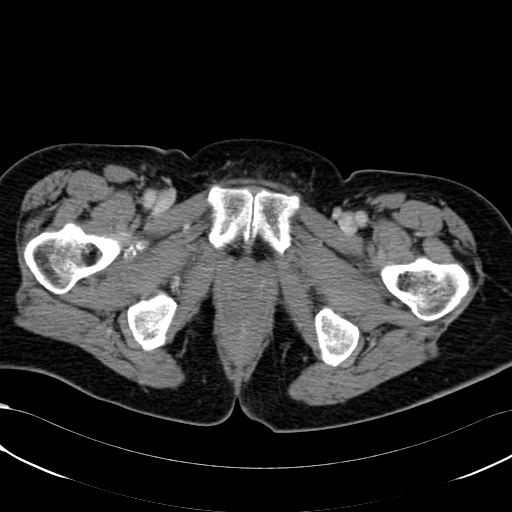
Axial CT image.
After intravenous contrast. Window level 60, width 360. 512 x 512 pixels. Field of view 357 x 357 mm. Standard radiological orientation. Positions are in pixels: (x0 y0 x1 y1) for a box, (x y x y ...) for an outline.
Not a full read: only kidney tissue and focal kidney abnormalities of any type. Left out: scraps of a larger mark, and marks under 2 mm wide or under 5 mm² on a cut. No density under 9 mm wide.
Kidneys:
This slice is about 16 cm below the level of the kidneys and shows no kidney.